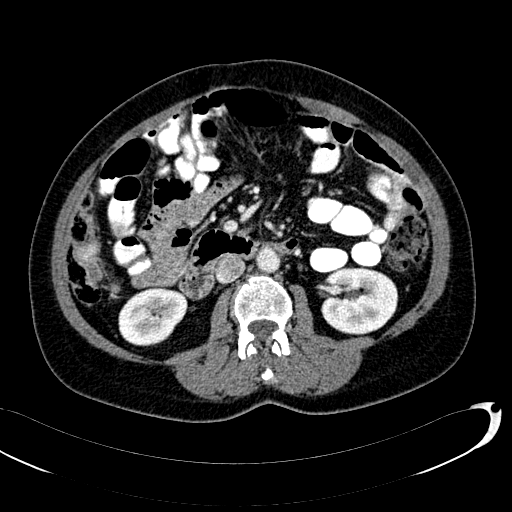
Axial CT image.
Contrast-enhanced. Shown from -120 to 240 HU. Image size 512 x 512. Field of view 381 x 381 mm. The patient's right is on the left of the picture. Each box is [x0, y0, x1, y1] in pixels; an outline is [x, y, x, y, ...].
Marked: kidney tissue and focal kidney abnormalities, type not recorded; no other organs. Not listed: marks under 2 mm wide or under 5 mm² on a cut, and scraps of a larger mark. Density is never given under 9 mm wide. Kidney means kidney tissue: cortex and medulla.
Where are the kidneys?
Right kidney [118, 286, 189, 347]; the slice crosses its lower pole. Left kidney tissue: [321, 266, 400, 337], cut through its mid portion.
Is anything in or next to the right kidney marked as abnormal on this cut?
No. No lesion is recorded in the right kidney on this cut.
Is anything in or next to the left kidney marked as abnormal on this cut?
No. No lesion is recorded in the left kidney on this cut.